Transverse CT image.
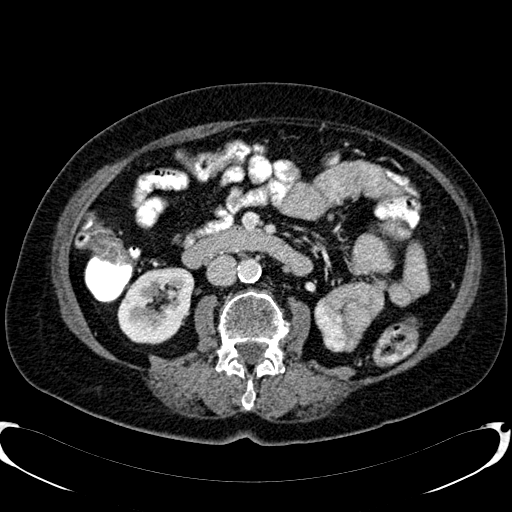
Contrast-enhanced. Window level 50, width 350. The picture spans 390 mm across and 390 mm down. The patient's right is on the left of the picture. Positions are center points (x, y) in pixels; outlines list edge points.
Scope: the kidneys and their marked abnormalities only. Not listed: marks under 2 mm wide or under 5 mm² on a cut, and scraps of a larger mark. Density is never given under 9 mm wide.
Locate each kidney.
Right kidney tissue: outline (168, 268) (184, 269) (192, 274) (194, 287) (192, 295) (190, 296) (189, 309) (186, 312) (184, 318) (182, 319) (179, 331) (175, 335) (170, 337) (168, 340) (164, 341) (163, 343) (135, 343) (122, 331) (118, 319) (119, 307) (121, 306) (121, 303) (125, 298) (127, 291) (139, 277) (141, 277) (143, 274) (151, 272) (152, 270). The left kidney is absent.
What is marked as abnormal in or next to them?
None to list on this cut.